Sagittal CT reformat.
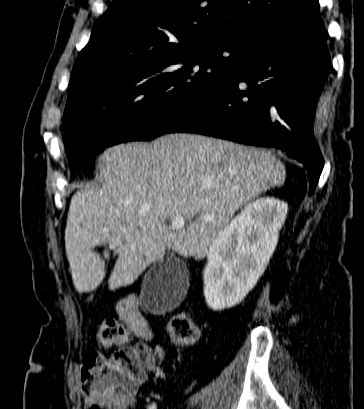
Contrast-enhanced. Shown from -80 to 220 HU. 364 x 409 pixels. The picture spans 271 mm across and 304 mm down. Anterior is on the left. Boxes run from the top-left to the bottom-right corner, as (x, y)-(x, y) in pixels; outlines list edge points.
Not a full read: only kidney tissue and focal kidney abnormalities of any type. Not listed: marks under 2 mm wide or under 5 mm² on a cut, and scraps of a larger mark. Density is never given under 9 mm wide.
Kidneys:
Right kidney tissue: (201, 194)-(290, 312).
No focal abnormality is recorded in the right kidney on this cut.